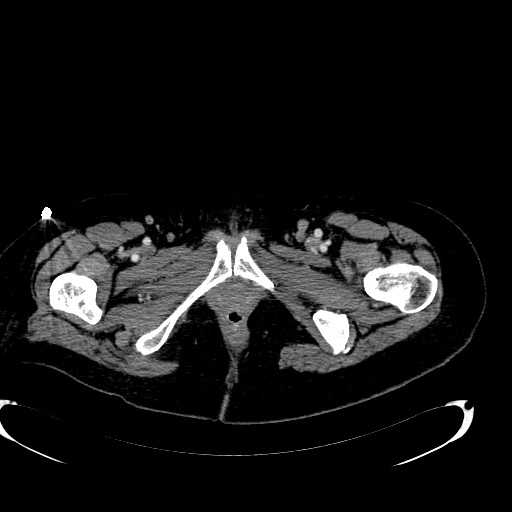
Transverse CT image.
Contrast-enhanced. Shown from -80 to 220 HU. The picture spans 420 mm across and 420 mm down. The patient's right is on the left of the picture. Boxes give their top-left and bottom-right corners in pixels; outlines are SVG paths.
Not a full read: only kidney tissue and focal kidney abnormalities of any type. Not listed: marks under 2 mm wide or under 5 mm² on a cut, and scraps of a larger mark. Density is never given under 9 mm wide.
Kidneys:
This slice is about 23 cm below the level of the kidneys and shows no kidney.